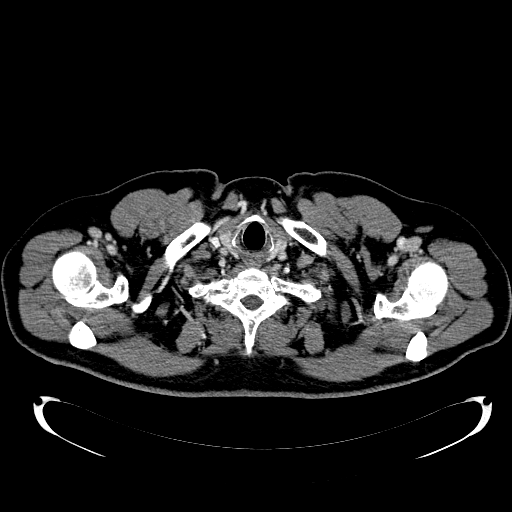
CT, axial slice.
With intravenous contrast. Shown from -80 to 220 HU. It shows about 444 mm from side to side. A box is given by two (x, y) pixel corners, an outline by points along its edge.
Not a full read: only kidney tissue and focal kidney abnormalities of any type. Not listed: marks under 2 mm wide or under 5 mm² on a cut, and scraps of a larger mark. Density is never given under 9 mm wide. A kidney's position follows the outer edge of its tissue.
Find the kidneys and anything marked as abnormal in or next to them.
No kidney is on this slice, which lies roughly 29 cm above the level of the kidneys.